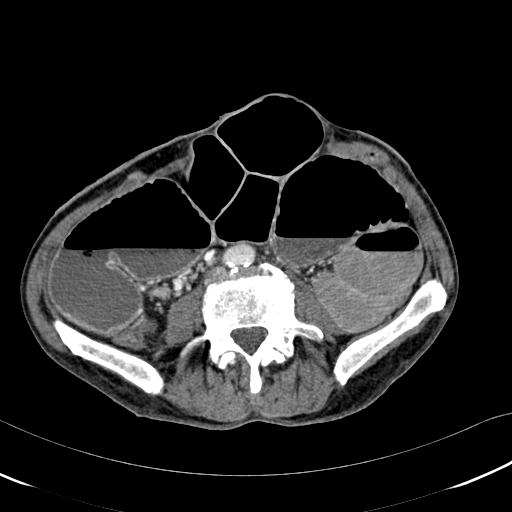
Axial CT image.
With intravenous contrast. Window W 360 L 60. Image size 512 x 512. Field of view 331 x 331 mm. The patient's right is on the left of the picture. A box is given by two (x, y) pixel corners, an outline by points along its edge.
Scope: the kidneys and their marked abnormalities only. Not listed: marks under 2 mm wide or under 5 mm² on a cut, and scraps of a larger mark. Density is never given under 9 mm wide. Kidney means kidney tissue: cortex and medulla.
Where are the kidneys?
This slice is roughly 6 cm below the level of the kidneys and shows no kidney.
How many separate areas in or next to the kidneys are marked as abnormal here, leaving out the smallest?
None.